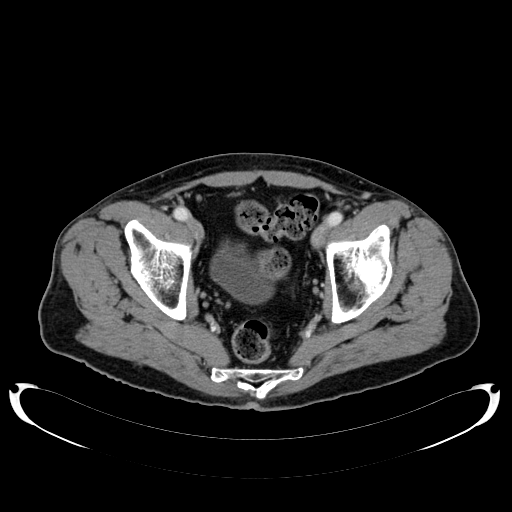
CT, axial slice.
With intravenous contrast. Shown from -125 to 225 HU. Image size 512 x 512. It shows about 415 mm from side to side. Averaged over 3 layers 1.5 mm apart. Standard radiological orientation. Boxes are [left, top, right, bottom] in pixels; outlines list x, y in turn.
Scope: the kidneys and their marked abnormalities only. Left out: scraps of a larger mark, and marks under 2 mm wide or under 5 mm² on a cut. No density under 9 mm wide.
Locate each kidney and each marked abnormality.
No kidney is on this slice, which lies roughly 15 cm below the level of the kidneys.